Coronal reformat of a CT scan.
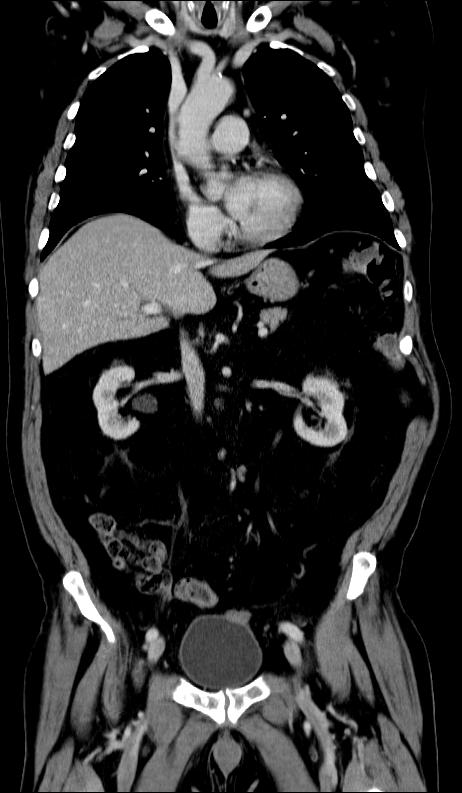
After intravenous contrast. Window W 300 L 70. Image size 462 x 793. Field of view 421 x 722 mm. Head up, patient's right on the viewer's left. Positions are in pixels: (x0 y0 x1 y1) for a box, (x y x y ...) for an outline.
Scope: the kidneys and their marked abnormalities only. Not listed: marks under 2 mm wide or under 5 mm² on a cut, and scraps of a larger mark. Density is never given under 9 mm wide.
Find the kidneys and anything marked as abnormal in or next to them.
Right kidney tissue: outline (119 366 132 367 134 370 134 376 131 382 122 384 115 394 115 397 120 404 118 411 125 422 127 422 129 419 138 420 139 426 138 429 128 438 117 440 109 437 102 431 97 416 98 410 94 404 93 392 99 378 109 370). Left kidney tissue: outline (310 376 321 376 332 379 339 386 343 395 343 417 347 426 347 436 345 440 343 440 333 447 319 447 302 440 297 435 294 428 293 418 296 411 299 415 302 415 304 417 306 424 310 428 316 431 320 431 326 427 325 421 318 414 320 414 322 411 320 403 311 396 304 394 302 390 302 384).
No abnormality is recorded in either kidney on this cut.